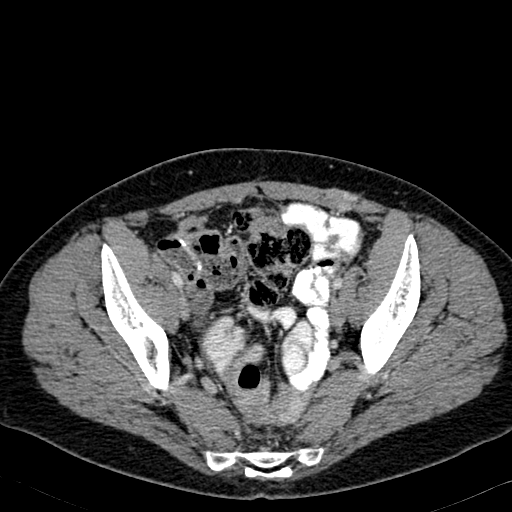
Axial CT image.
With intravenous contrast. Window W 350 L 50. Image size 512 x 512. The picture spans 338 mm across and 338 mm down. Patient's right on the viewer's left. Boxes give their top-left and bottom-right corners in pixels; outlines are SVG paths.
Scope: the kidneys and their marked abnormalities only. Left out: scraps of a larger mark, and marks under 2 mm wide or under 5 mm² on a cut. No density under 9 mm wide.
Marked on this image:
No kidney is on this slice, which lies about 11 cm below the level of the kidneys.